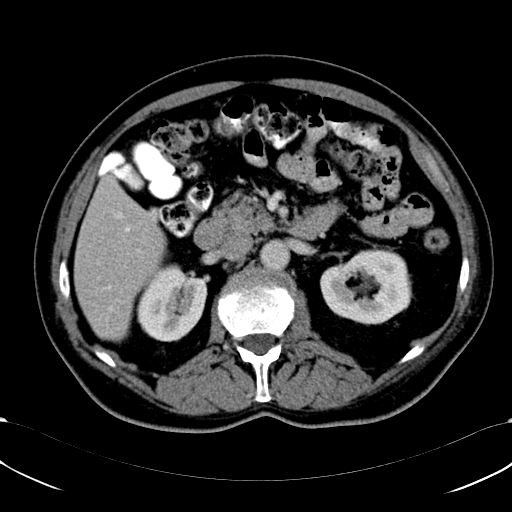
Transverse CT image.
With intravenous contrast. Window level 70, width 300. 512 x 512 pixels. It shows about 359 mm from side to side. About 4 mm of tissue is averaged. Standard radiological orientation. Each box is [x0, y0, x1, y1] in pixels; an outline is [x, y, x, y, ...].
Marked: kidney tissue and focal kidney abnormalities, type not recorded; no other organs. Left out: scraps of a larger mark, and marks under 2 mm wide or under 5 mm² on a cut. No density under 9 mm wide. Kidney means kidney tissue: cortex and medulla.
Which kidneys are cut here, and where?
The right renal parenchyma is at [136, 265, 209, 343], at the level of its upper third. Left kidney [318, 248, 413, 326].
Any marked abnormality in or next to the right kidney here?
No. The right kidney shows no marked lesion here.
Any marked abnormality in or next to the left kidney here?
No. No lesion is recorded in the left kidney on this cut.